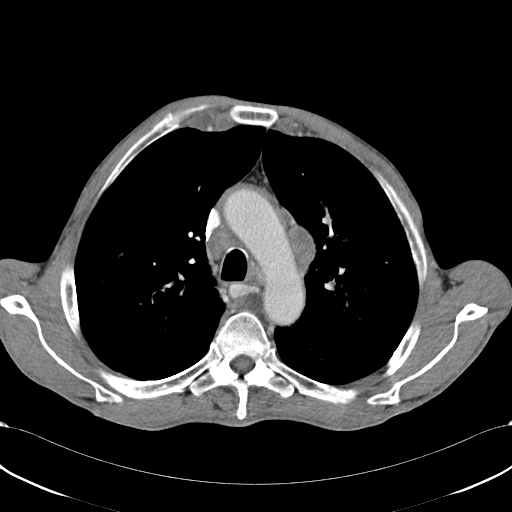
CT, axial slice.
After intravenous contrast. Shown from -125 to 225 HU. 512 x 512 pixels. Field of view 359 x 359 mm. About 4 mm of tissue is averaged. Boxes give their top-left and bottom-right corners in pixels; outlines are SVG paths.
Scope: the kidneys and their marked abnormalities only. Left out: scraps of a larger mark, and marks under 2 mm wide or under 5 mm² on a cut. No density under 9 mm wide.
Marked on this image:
No kidney is on this slice, which lies roughly 23 cm above the level of the kidney.